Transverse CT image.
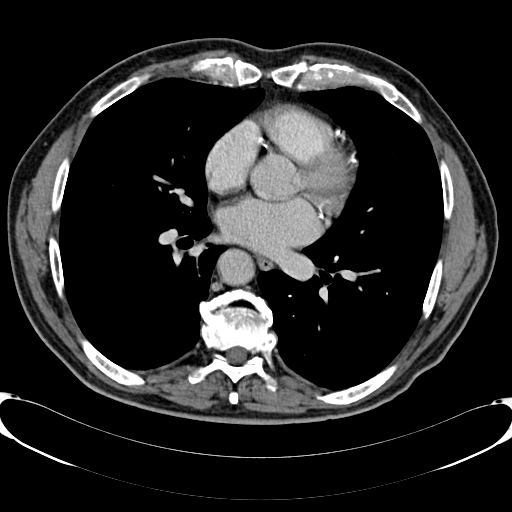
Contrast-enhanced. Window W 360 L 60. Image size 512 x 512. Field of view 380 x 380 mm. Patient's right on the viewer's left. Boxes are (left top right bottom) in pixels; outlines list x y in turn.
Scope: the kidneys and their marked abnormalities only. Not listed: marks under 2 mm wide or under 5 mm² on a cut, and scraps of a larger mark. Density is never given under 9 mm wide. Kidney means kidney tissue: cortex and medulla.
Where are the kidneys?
The slice lies above the level of the kidneys, by roughly 12 cm; no kidney tissue is cut.
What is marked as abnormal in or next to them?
None.